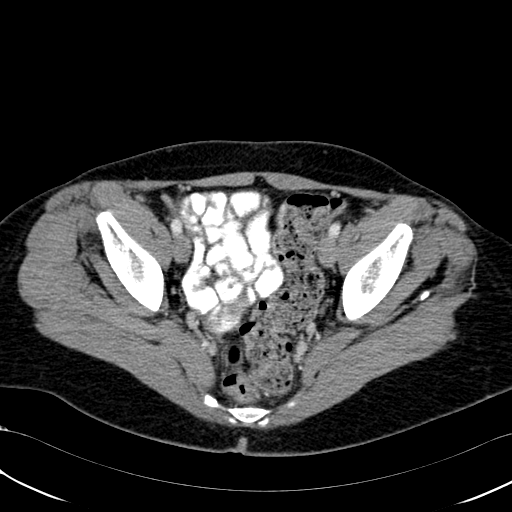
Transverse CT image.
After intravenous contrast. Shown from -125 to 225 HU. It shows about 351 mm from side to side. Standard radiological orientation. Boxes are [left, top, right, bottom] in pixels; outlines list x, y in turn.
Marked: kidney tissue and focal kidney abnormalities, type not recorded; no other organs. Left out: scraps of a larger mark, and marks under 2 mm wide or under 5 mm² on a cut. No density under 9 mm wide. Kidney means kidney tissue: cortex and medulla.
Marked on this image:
This slice is roughly 13 cm below the level of the kidneys and shows no kidney.